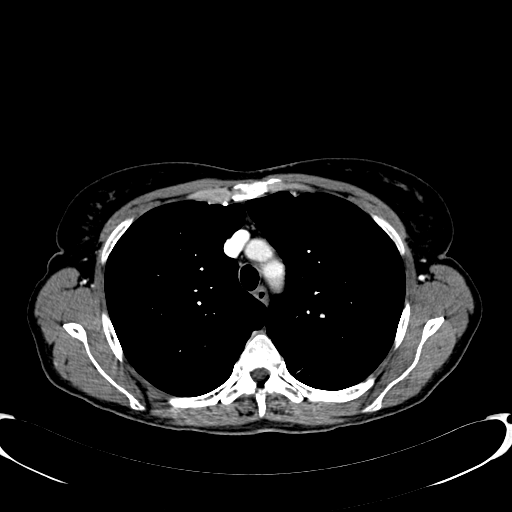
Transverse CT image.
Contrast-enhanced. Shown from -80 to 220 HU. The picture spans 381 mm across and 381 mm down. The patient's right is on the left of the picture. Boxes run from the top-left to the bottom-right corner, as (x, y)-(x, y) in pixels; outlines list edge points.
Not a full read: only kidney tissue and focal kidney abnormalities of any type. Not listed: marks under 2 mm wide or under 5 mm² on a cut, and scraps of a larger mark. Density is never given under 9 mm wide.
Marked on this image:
This slice is roughly 20 cm above the level of the kidneys and shows no kidney.